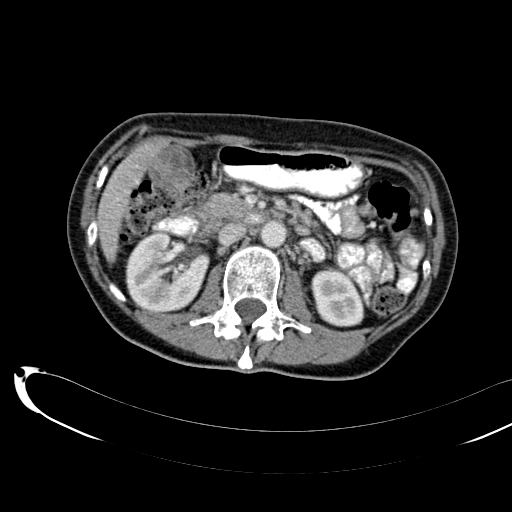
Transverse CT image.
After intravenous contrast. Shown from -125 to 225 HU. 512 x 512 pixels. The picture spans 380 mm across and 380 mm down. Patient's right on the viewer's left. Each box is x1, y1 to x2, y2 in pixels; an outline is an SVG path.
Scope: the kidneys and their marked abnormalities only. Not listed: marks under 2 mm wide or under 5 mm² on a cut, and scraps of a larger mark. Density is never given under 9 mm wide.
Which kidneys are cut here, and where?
The right renal parenchyma is at x1=125 y1=231 x2=211 y2=313, cut through its middle third. Left kidney x1=311 y1=267 x2=366 y2=328, at the level of its lower third.
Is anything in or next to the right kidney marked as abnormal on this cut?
No. No lesion is recorded in the right kidney on this cut.
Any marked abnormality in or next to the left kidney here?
No. No focal abnormality is marked in the left kidney on this image.